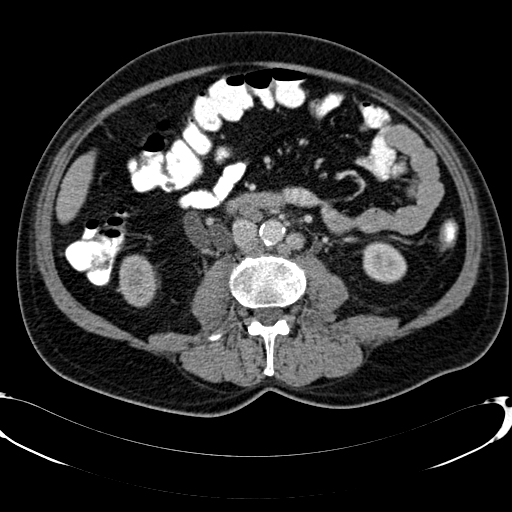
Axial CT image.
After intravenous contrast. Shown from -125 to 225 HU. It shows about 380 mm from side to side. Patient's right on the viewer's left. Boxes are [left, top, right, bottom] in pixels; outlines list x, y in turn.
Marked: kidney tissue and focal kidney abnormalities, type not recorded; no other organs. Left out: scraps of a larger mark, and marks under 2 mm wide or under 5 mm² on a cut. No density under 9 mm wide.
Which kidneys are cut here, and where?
Right kidney tissue: outline [135, 255, 143, 256, 145, 259, 150, 261, 152, 266, 154, 267, 155, 277, 158, 280, 158, 287, 156, 288, 154, 299, 146, 306, 133, 305, 129, 302, 127, 297, 121, 291, 120, 288, 120, 274, 125, 259], at the level of its lower pole. Left kidney tissue: outline [372, 243, 387, 243, 392, 245, 404, 257, 407, 263, 407, 271, 406, 275, 399, 282, 381, 283, 369, 278, 366, 275, 364, 271, 364, 266, 362, 264, 364, 263, 362, 257, 364, 256, 365, 248], cut through its lower pole.
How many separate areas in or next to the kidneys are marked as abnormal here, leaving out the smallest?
None.
No focal abnormality is marked in either kidney on this image.